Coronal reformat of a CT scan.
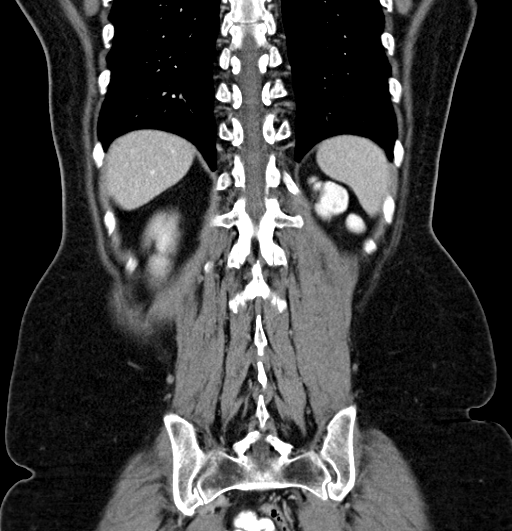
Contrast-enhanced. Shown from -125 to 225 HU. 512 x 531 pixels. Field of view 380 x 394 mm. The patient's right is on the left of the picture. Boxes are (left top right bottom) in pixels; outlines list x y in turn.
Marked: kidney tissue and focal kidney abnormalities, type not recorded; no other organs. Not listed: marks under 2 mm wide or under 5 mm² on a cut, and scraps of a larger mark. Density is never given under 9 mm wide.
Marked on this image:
The right renal parenchyma is at (142 213 180 278). The left kidney is not seen on this cut.
No focal lesion is recorded in the right kidney on this cut.